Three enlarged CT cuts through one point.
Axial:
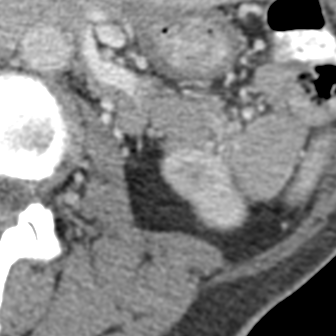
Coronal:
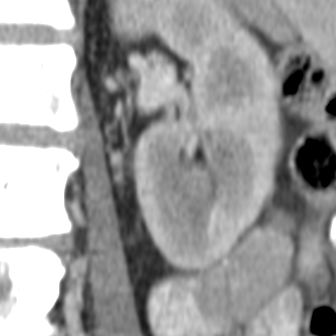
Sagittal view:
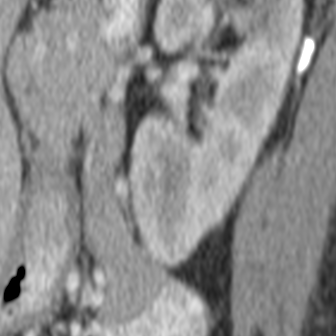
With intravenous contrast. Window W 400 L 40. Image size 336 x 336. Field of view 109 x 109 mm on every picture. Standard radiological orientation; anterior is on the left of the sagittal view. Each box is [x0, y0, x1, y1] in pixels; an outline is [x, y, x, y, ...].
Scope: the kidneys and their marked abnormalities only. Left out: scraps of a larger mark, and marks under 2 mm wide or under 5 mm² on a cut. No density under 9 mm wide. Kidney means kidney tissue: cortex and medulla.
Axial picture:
Left kidney tissue: [161, 146, 248, 230], cut through its lower pole.
The left kidney shows no marked focal lesion here.
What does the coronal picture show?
Left kidney tissue: [114, 0, 284, 273].
No focal lesion is recorded in the left kidney on this cut.
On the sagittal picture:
Left kidney tissue: in two parts, outline [248, 0, 302, 0, 302, 29, 292, 58, 285, 91, 268, 135, 255, 155, 256, 160, 247, 166, 238, 185, 236, 194, 218, 225, 210, 229, 204, 235, 188, 259, 166, 266, 156, 257, 148, 244, 147, 238, 140, 225, 140, 215, 133, 202, 137, 190, 131, 184, 133, 173, 131, 159, 135, 155, 134, 140, 137, 136, 138, 127, 145, 120, 163, 119, 170, 122, 171, 130, 176, 137, 185, 138, 190, 141, 185, 146, 187, 147, 204, 141, 203, 136, 210, 126, 214, 110, 218, 72, 228, 63, 240, 38, 244, 22, 244, 9] and outline [162, 0, 203, 0, 213, 30, 210, 33, 195, 38, 182, 47, 169, 49, 160, 46, 157, 36, 157, 26, 159, 12, 163, 4] (cut off by the picture's edge).
No focal lesion is recorded in the left kidney on this cut.